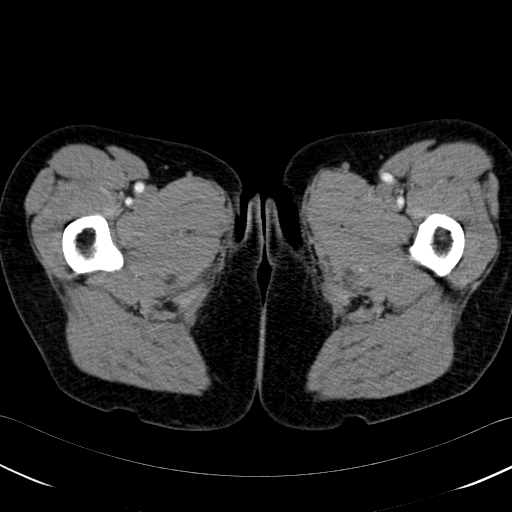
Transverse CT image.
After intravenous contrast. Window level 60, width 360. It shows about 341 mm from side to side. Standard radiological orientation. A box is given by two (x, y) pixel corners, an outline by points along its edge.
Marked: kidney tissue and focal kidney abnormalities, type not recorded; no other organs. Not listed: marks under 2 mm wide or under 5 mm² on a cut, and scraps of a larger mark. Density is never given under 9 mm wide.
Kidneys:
This slice is roughly 25 cm below the level of the kidneys and shows no kidney.